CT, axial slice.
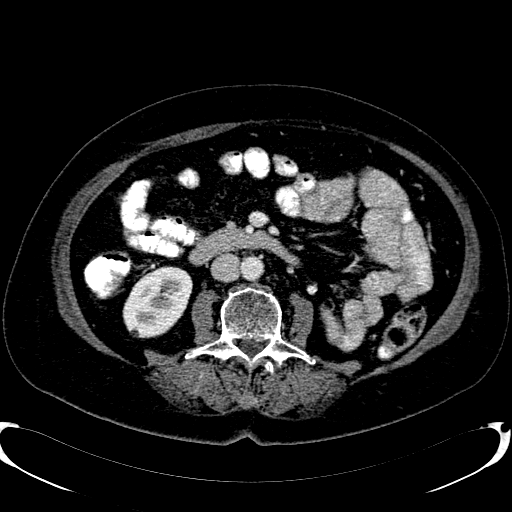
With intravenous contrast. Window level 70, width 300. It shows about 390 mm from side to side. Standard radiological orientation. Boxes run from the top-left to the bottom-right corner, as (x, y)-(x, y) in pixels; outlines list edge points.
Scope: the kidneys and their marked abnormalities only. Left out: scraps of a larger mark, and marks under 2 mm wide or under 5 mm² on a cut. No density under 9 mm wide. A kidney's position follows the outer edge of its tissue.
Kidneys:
The right renal parenchyma is at (121, 265)-(194, 341), at the level of its lower third. There is no left kidney.
[{"finding": "focal abnormality", "kidney": "right", "site": "posterolateral part", "size": "9 by 8 mm", "location": "(128, 327)-(140, 340)"}]